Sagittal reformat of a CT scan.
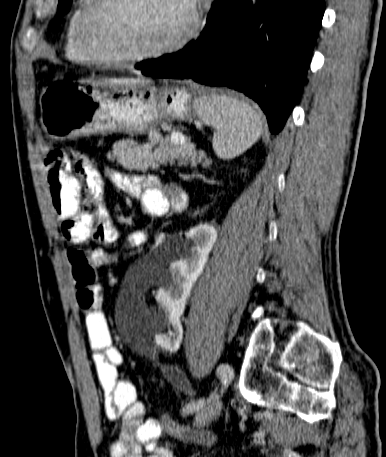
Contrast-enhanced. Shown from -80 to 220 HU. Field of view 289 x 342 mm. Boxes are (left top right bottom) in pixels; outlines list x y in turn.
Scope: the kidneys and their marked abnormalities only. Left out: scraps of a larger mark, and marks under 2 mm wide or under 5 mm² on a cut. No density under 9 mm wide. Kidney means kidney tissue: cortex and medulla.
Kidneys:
The left renal parenchyma is at (153 220 219 357).
No focal abnormality is marked in the left kidney on this image.